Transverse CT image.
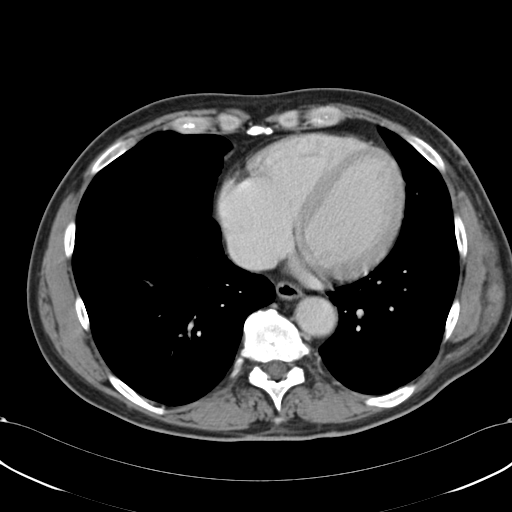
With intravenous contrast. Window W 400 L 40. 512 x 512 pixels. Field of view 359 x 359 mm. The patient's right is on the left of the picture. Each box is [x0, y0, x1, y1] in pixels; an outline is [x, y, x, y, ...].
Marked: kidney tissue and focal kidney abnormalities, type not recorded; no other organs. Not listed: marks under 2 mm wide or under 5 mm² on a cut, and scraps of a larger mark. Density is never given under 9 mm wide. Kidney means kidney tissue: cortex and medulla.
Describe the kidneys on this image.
This slice is roughly 9 cm above the level of the kidneys and shows no kidney.